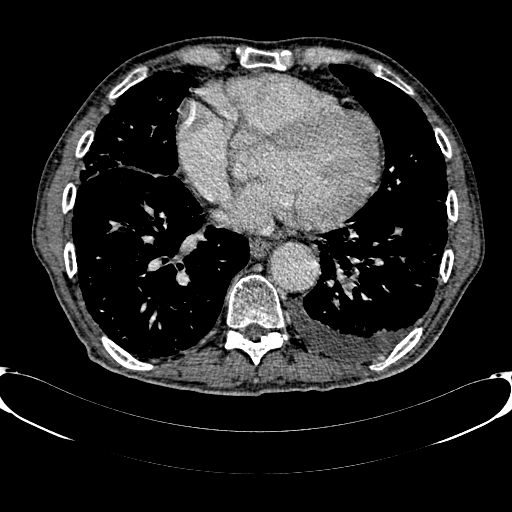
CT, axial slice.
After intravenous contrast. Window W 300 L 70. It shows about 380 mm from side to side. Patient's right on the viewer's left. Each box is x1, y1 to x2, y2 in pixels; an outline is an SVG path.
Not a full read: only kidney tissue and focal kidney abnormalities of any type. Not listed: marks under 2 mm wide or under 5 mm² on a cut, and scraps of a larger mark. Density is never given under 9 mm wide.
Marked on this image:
No kidney is on this slice, which lies roughly 8 cm above the level of the kidneys.